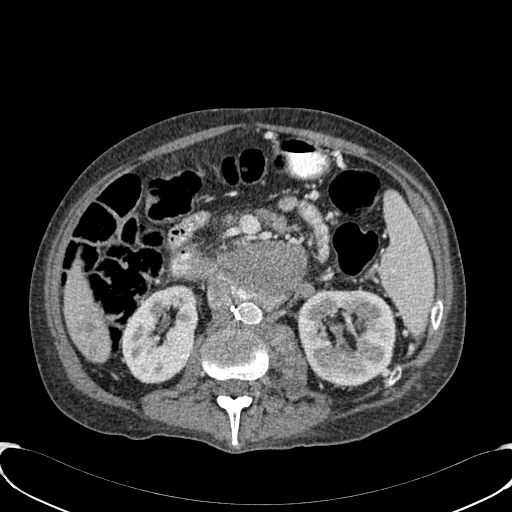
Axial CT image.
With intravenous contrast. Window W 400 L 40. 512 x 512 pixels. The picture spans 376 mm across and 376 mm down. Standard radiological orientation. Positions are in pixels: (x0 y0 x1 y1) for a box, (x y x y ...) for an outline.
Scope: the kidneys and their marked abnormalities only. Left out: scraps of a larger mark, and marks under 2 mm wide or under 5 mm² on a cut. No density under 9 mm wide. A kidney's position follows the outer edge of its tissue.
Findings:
The right renal parenchyma is at (121 285 200 385); the slice crosses its mid portion. Left kidney (297 289 397 386).
No focal abnormality is marked in either kidney on this image.